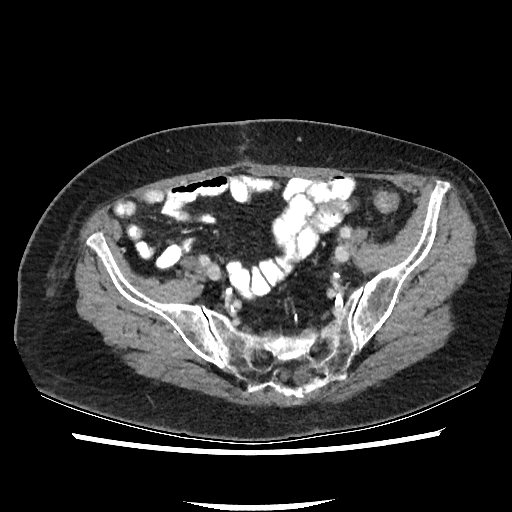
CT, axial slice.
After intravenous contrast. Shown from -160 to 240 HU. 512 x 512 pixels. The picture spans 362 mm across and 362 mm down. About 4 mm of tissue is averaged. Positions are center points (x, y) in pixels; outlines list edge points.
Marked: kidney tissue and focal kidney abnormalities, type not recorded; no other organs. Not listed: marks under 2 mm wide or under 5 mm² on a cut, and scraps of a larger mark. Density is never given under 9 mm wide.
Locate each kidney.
This slice is roughly 8 cm below the level of the kidneys and shows no kidney.
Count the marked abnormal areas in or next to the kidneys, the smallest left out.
None.